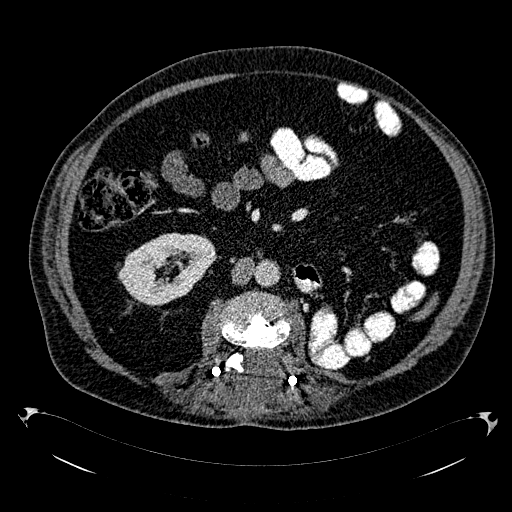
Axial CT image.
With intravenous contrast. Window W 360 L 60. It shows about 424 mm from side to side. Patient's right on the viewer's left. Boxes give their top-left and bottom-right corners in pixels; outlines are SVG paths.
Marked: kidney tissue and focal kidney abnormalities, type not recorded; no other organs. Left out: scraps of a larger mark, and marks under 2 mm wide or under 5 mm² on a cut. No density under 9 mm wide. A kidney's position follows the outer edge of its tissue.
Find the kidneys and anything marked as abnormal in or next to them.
Right kidney tissue: x1=118 y1=231 x2=218 y2=308. The left kidney is absent.
No lesion is recorded in the right kidney on this cut.